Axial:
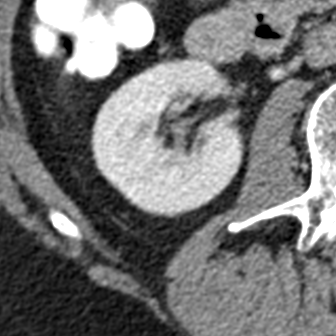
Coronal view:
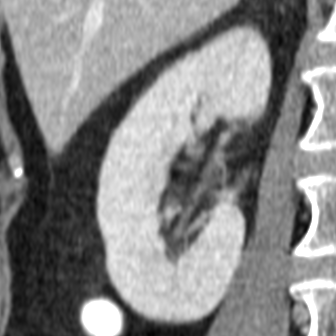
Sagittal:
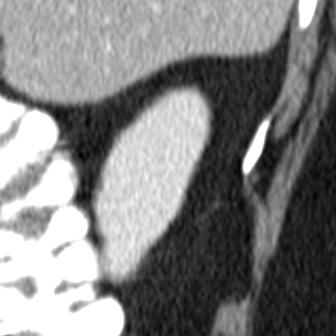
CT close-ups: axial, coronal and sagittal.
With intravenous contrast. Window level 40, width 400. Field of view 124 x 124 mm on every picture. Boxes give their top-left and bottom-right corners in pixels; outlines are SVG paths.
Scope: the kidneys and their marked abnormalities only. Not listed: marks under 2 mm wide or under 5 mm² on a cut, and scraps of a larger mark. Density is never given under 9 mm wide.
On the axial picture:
The right renal parenchyma is at x1=90 y1=59 x2=244 y2=217.
No focal abnormality is marked in the right kidney on this image.
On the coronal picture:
Right kidney tissue: x1=95 y1=28 x2=273 y2=326.
No focal abnormality is marked in the right kidney on this image.
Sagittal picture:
Right kidney tissue: x1=94 y1=88 x2=212 y2=282.
No focal abnormality is marked in the right kidney on this image.